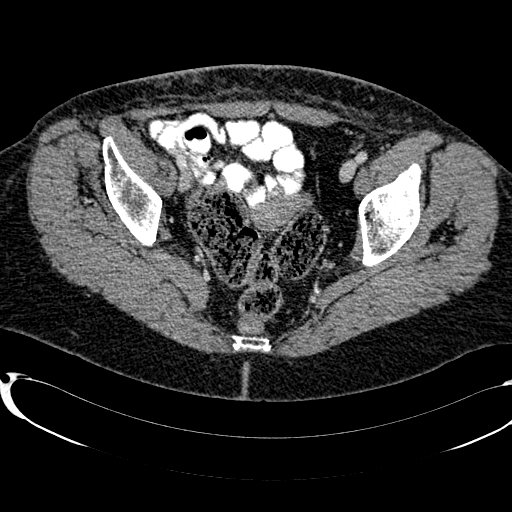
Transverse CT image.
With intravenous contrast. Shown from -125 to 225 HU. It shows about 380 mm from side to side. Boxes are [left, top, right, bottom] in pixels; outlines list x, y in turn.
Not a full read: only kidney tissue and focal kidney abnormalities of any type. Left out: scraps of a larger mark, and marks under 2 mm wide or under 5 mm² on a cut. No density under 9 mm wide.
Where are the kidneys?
No kidney is on this slice, which lies about 10 cm below the level of the kidneys.
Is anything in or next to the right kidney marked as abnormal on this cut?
No.
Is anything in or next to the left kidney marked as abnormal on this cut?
No.